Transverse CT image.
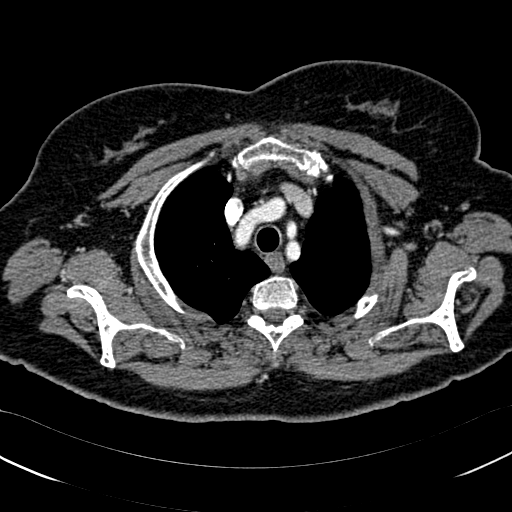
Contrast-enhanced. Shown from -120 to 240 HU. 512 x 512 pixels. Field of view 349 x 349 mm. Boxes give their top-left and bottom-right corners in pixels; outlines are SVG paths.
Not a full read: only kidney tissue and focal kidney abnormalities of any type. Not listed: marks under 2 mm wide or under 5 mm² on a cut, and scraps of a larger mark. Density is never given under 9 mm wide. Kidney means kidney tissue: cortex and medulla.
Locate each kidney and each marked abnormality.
The slice lies above the level of the kidneys, by roughly 19 cm; no kidney tissue is cut.